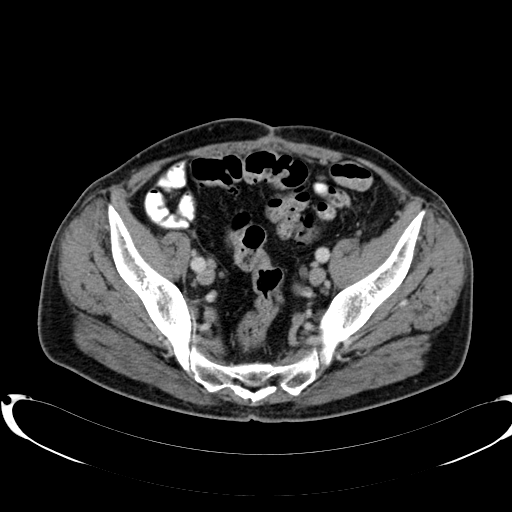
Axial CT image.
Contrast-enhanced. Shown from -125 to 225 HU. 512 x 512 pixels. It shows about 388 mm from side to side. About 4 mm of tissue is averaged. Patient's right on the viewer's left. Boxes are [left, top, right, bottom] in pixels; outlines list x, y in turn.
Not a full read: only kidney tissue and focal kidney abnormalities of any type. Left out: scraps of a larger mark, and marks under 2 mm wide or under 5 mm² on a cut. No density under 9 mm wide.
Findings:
No kidney is on this slice, which lies about 9 cm below the level of the kidneys.